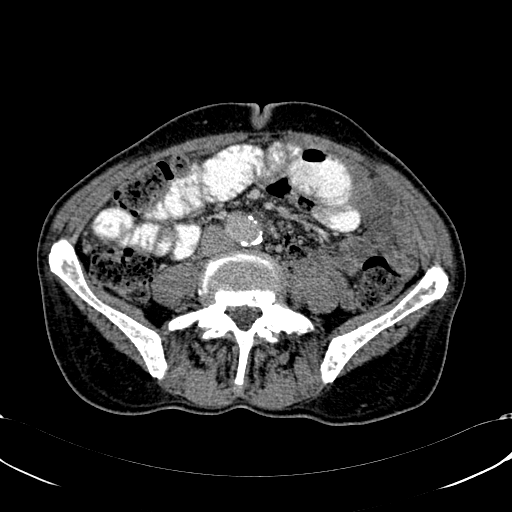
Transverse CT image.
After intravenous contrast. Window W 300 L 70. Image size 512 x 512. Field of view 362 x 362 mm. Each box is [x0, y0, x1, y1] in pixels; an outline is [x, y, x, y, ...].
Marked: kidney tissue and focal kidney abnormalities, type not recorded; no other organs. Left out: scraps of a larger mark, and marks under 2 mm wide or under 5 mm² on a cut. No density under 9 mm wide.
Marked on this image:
The slice lies below the level of the kidneys, by less than 3 cm; no kidney tissue is cut.